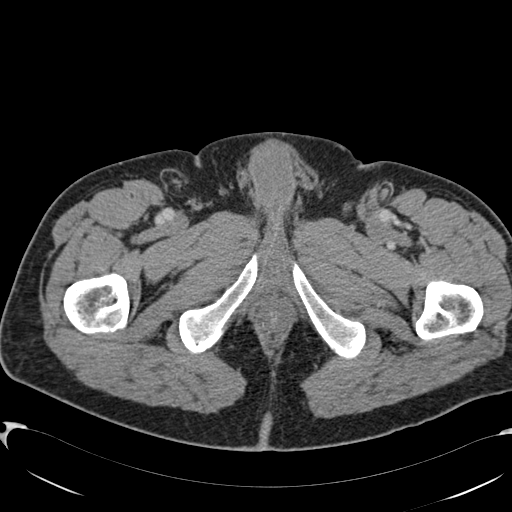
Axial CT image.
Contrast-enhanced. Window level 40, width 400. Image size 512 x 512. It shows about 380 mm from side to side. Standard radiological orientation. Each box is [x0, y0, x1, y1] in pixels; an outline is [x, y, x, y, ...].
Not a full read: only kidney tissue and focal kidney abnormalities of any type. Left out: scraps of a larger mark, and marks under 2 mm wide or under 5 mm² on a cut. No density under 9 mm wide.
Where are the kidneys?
The slice lies below the level of the kidney, by about 24 cm; no kidney tissue is cut.
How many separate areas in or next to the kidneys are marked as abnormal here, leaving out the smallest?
None.